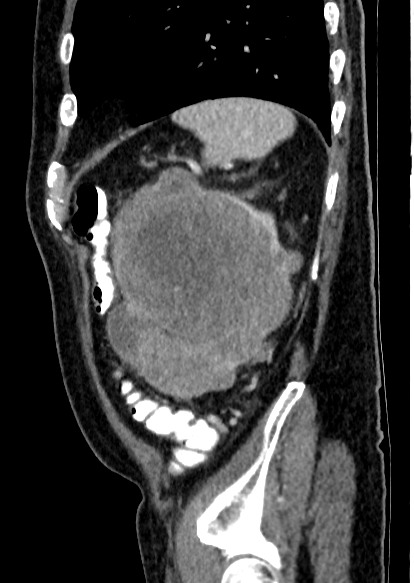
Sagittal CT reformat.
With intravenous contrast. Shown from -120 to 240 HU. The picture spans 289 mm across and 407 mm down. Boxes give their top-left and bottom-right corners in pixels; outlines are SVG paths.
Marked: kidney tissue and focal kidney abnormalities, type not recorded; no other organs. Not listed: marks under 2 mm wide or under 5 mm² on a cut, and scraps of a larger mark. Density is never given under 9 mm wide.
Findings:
Left kidney tissue: outline M234 194L242 197L247 196L249 198L250 202L257 208L270 212L276 221L279 238L275 239L272 237V235L267 230L266 226L260 221L252 218L248 213L239 208H237L236 206L240 203L236 202L234 200L233 195Z.
- The left kidney has an abnormality of 162 by 140 mm, outline M175 166L182 167L191 172L192 178L204 189L232 195L237 202H240L237 206L244 211L248 212L255 219L264 223L267 226V229L288 252H297L304 257L303 264L291 276L289 280L291 285V305L289 312L285 317L283 323L269 332L263 340L265 343H271L267 347L266 355L263 361L256 362L250 360L239 365L234 370L233 374L235 379L229 388L224 390L205 392L202 395L190 398H178L155 388L121 359L116 353L112 343L109 341L107 333L108 315L118 306L119 302L123 298L119 289L116 286L113 262V233L116 228V223L121 212V207L126 202L138 196L140 194L139 191L141 189L152 185L161 177L164 171Z; average density 55 HU, hypodense to the adjacent parenchyma (90 HU).